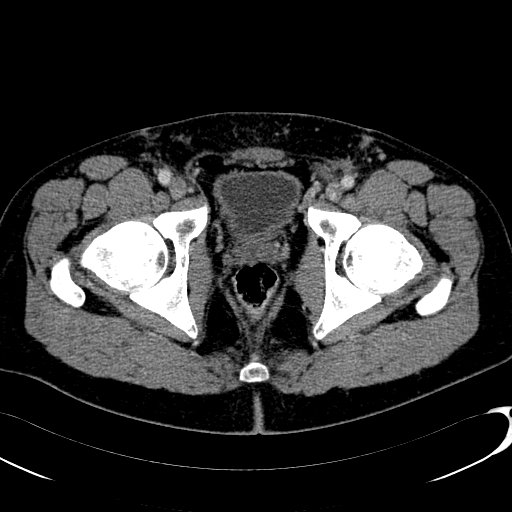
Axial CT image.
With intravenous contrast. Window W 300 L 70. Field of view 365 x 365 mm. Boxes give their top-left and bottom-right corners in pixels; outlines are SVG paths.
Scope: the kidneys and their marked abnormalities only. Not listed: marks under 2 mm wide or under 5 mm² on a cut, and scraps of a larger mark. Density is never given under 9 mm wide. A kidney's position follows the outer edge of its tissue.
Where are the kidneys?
This slice is about 20 cm below the level of the kidneys and shows no kidney.
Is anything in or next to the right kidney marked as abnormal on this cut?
No.
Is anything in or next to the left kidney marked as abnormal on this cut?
No.